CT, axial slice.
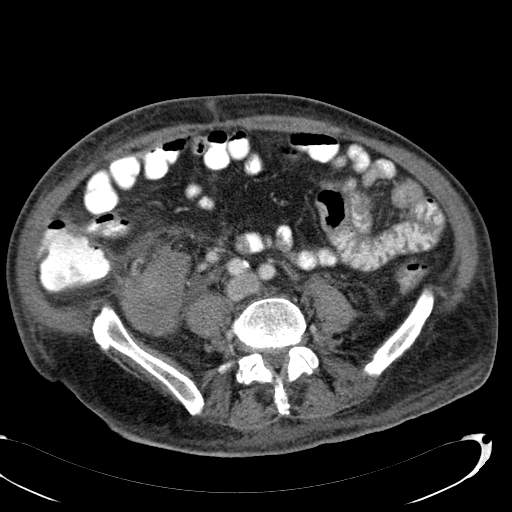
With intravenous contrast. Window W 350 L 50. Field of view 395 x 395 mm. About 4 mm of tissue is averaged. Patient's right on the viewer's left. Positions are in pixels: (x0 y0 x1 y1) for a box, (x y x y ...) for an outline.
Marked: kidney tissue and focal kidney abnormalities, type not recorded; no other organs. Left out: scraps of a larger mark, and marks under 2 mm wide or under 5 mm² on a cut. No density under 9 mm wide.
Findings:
On the right, this cut meets only the lesion; it joins the kidney tissue on other slices. The left kidney is not seen on this cut.
- Lesion of the right kidney, 70 mm, outline (159 246 167 246 179 249 185 252 190 259 190 272 186 285 184 307 180 324 171 333 163 337 153 336 132 327 126 320 118 299 119 288 124 279 130 276 131 269 154 252 156 248); average density 40 HU.